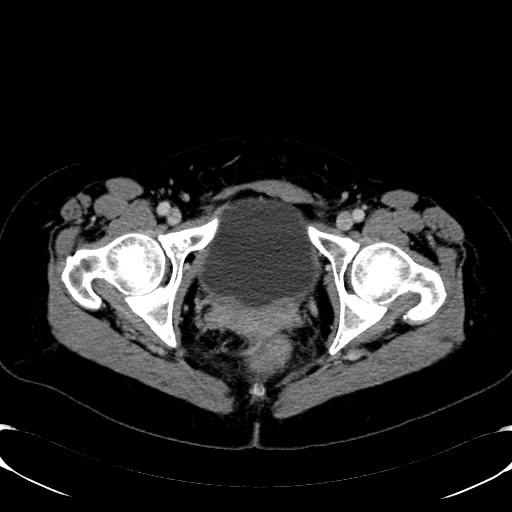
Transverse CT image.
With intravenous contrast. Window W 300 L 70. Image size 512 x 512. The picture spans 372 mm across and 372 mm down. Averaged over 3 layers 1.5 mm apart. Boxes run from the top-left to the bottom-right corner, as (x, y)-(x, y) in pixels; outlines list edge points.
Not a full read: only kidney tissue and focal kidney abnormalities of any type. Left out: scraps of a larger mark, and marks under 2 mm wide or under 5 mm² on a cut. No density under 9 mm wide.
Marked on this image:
The slice lies below the level of the kidneys, by about 16 cm; no kidney tissue is cut.